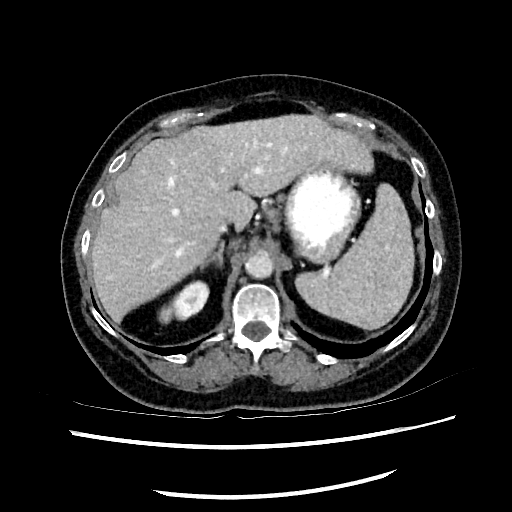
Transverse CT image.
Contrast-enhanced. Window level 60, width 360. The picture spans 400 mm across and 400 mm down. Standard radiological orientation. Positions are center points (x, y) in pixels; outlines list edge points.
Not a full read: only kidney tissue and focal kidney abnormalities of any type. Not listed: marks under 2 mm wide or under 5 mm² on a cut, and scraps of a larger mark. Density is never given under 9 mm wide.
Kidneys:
Right kidney tissue: outline (197, 281) (202, 282) (209, 289) (209, 296) (207, 298) (207, 302) (204, 308) (197, 314) (184, 319) (178, 318) (175, 313) (171, 321) (163, 322) (160, 318) (161, 311) (164, 308) (169, 307) (173, 299) (181, 291) (190, 284), cut through its upper pole. The left kidney is not seen on this cut.
No focal abnormality is recorded in the right kidney on this cut.